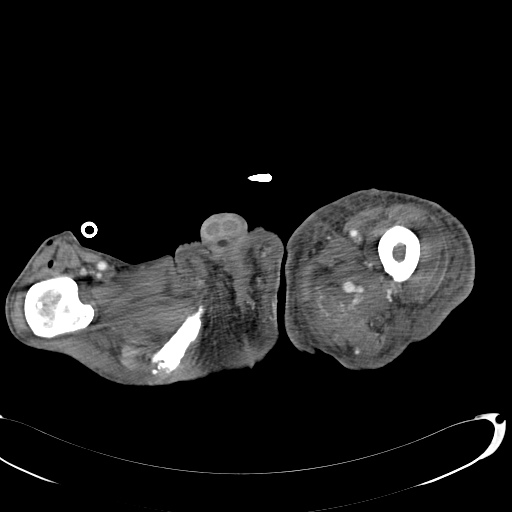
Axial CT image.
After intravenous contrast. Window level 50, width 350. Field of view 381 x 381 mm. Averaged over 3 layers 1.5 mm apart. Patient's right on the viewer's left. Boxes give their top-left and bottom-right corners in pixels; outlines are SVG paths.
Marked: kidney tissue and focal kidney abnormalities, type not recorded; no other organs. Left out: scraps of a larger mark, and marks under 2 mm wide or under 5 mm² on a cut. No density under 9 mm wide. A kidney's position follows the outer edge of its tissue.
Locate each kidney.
No kidney is on this slice, which lies roughly 20 cm below the level of the kidney.
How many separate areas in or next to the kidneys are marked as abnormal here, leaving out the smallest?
None.